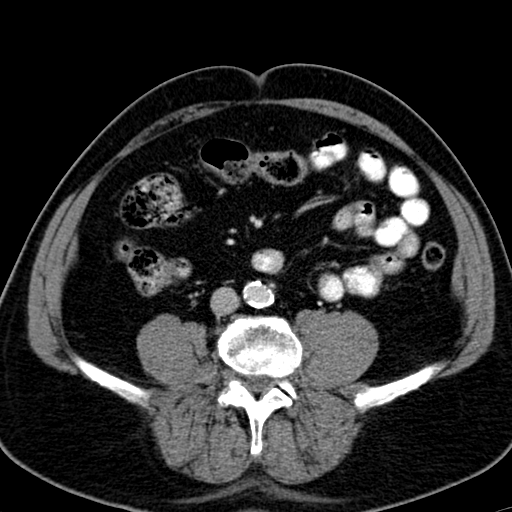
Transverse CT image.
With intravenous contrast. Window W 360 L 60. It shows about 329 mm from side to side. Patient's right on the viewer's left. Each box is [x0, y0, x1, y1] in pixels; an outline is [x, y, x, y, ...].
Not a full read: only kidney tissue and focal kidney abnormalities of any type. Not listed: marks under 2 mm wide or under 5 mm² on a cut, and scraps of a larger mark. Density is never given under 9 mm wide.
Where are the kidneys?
The slice lies below the level of the kidneys, by less than 3 cm; no kidney tissue is cut.
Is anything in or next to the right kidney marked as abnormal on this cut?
No.
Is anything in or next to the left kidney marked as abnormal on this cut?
No.